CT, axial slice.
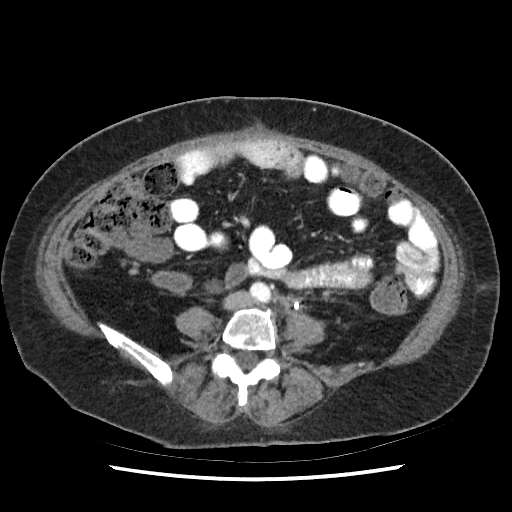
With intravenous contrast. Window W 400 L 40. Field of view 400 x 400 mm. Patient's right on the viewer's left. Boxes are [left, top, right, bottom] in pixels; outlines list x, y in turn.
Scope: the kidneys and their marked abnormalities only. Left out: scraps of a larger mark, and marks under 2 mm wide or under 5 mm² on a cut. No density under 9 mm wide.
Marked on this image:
This slice is less than 3 cm below the level of the kidneys and shows no kidney.